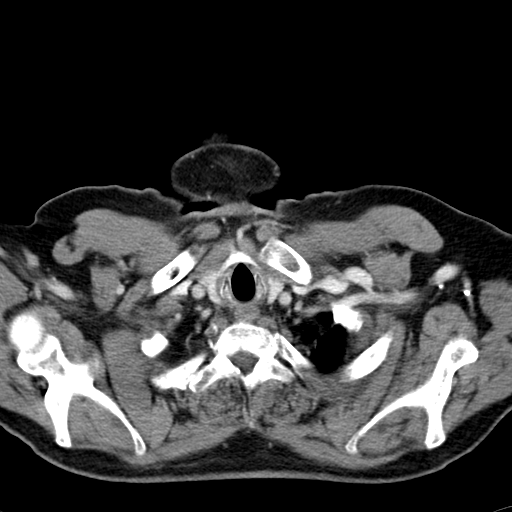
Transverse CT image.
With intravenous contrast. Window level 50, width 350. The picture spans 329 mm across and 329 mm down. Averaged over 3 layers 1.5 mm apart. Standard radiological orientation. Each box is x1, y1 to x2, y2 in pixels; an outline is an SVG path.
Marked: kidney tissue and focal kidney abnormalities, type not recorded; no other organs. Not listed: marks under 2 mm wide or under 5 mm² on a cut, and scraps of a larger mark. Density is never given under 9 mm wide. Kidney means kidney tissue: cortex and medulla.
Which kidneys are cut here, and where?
This slice is roughly 22 cm above the level of the kidneys and shows no kidney.
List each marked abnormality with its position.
None.